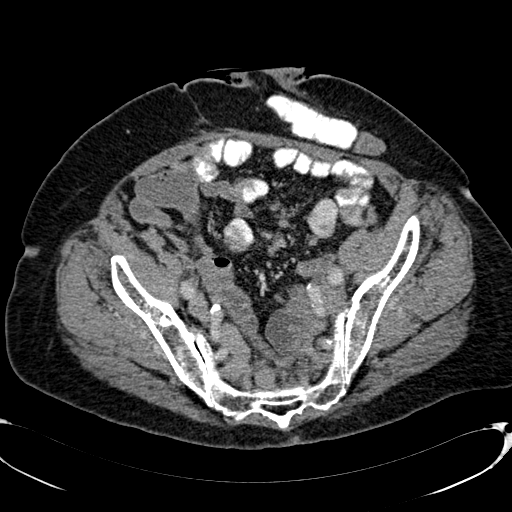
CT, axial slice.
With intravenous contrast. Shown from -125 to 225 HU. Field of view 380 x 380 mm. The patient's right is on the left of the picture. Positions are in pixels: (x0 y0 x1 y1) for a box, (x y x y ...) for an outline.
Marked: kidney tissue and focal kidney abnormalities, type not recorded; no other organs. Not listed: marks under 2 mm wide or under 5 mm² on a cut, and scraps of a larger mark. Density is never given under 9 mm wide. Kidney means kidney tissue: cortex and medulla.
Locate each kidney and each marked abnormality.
No kidney is on this slice, which lies about 6 cm below the level of the kidneys.